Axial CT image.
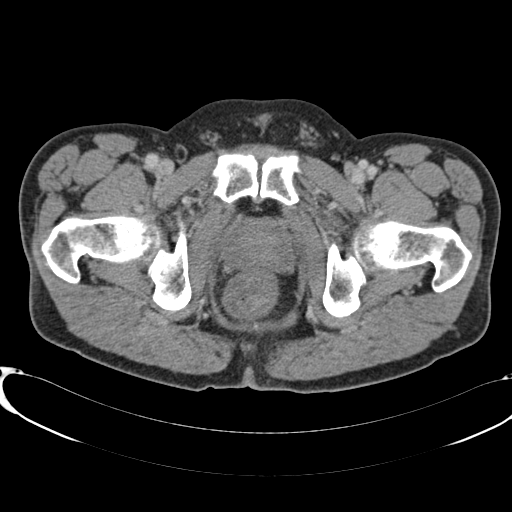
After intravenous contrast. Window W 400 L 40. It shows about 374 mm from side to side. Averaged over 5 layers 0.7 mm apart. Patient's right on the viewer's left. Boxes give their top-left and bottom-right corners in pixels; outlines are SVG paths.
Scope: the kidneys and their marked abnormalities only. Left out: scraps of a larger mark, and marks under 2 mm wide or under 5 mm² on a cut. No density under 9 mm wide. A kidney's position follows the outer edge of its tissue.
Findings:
No kidney is on this slice, which lies about 21 cm below the level of the kidneys.